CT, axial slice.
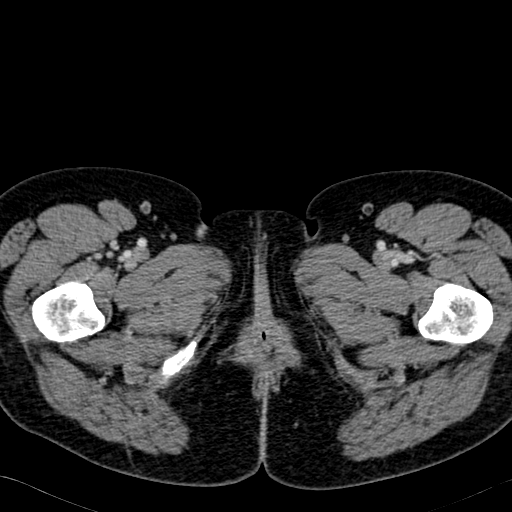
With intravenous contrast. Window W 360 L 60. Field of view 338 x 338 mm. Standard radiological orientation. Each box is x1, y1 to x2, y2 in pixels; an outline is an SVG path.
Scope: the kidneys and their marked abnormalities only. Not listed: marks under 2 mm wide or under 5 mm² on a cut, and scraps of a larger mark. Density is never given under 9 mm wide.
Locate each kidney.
This slice is roughly 23 cm below the level of the kidneys and shows no kidney.
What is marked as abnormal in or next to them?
None.